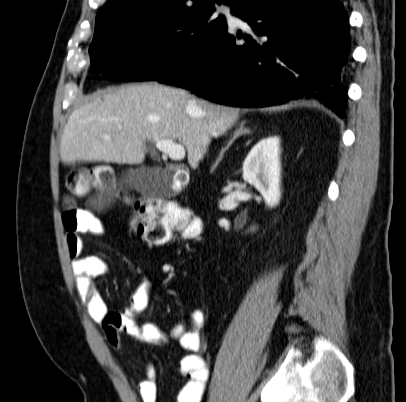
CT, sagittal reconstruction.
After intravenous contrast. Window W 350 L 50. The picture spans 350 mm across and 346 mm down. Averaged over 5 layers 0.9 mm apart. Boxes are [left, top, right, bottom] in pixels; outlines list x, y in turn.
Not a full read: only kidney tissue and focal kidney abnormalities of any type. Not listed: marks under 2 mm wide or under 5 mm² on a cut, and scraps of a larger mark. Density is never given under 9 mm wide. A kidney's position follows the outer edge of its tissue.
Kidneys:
Right kidney tissue: [241, 134, 282, 208].
No focal abnormality is marked in the right kidney on this image.